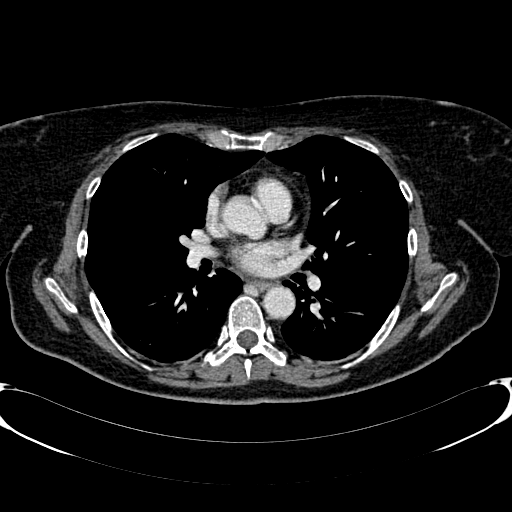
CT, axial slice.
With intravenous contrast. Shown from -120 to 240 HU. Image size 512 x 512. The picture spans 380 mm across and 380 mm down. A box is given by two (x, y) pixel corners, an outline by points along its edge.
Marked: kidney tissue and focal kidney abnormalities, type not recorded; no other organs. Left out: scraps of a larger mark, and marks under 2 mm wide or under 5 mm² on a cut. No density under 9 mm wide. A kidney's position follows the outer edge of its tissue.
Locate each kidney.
This slice is about 14 cm above the level of the kidney and shows no kidney.
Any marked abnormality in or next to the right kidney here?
No.
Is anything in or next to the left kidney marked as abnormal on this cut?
No.